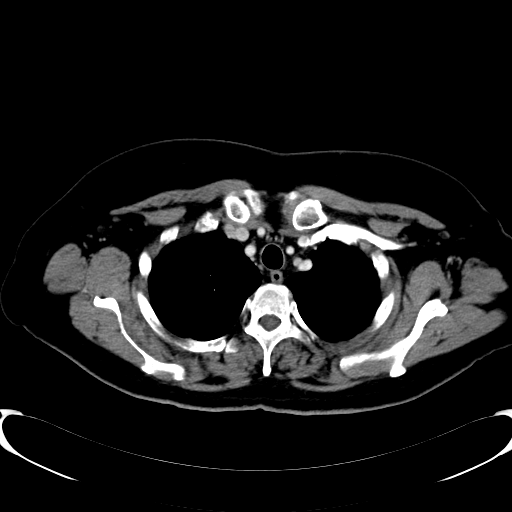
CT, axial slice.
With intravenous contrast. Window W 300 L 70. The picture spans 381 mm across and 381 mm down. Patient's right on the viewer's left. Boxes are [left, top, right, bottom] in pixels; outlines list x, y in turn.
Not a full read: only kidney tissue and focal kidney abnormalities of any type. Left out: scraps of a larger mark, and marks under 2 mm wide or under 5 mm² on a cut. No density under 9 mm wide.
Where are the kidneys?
This slice is roughly 25 cm above the level of the kidneys and shows no kidney.
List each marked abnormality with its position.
None.